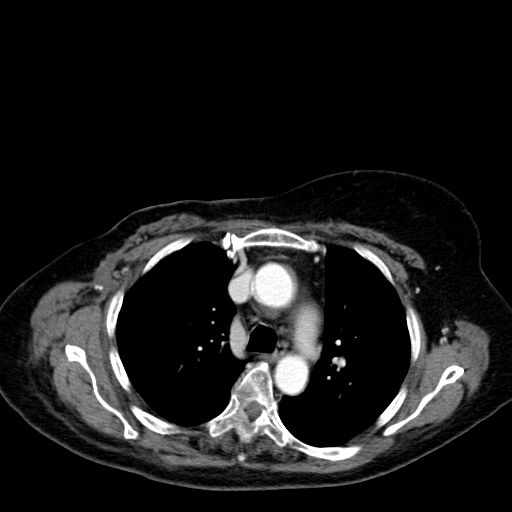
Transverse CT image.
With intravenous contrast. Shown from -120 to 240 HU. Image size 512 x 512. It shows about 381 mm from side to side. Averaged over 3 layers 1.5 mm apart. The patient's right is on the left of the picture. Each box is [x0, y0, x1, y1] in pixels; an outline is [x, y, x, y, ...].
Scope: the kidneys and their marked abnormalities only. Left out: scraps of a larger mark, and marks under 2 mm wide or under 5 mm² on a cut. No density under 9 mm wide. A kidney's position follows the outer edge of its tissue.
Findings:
This slice is about 14 cm above the level of the kidneys and shows no kidney.